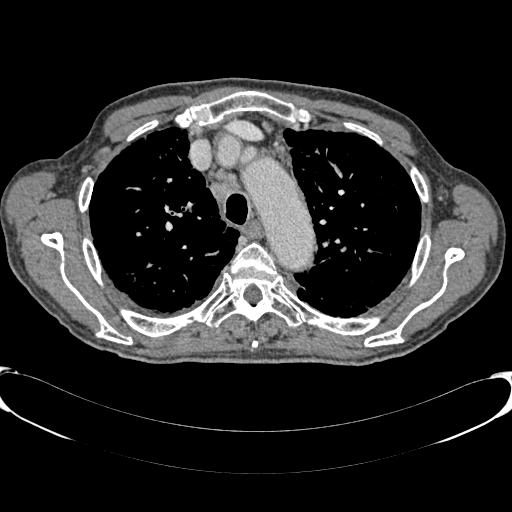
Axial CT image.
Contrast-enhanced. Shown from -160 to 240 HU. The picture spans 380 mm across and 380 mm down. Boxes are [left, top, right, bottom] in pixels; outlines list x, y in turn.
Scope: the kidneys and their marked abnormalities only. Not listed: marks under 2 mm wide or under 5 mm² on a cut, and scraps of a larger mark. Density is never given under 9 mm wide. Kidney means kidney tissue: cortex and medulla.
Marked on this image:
No kidney is on this slice, which lies about 20 cm above the level of the kidneys.